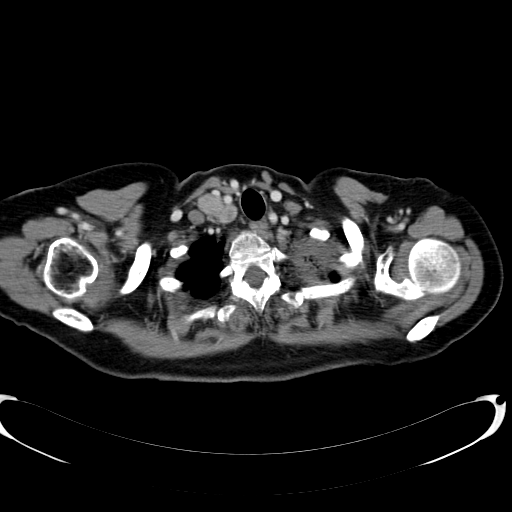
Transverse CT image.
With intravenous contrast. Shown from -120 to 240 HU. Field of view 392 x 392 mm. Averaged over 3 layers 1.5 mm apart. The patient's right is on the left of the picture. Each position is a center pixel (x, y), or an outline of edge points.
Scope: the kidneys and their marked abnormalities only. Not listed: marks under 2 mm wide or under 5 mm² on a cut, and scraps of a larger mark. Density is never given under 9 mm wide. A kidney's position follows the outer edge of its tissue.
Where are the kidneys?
The slice lies above the level of the kidneys, by roughly 25 cm; no kidney tissue is cut.
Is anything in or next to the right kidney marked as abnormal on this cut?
No.
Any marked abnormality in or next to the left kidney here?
No.